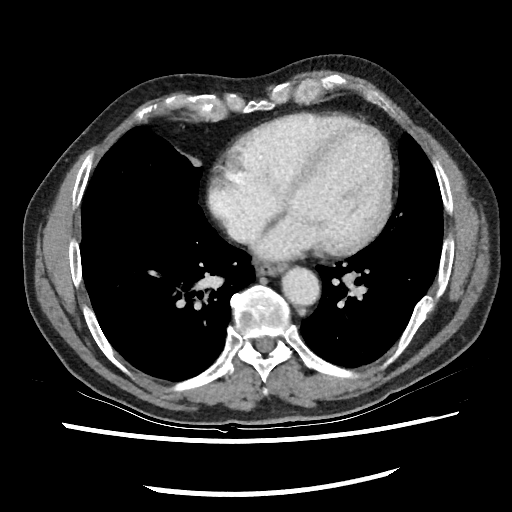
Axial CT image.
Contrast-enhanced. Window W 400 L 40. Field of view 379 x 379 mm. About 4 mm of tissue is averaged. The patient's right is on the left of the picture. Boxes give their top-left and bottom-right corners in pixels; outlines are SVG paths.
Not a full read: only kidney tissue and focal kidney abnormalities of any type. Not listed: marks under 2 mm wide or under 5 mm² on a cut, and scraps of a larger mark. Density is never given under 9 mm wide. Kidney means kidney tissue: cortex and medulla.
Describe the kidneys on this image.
This slice is about 10 cm above the level of the kidneys and shows no kidney.